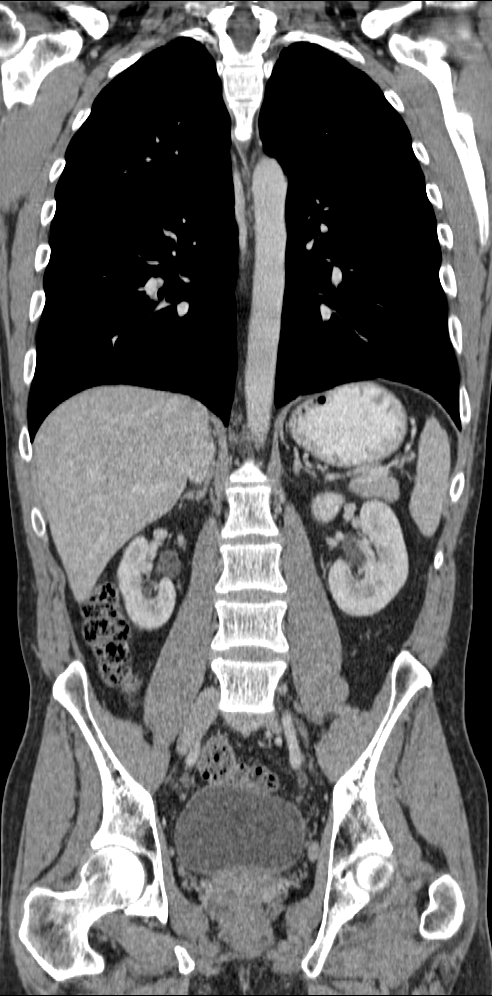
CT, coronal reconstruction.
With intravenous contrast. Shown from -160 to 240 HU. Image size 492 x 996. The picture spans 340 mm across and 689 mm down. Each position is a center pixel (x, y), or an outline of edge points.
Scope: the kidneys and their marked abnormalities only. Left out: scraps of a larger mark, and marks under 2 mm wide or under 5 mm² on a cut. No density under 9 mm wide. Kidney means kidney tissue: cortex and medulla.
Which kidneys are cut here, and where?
Right kidney tissue: outline (138, 536) (144, 536) (148, 548) (146, 550) (146, 558) (141, 563) (149, 564) (153, 567) (150, 571) (140, 574) (139, 584) (142, 586) (142, 591) (145, 592) (150, 599) (152, 599) (158, 593) (158, 586) (165, 579) (168, 579) (173, 584) (176, 590) (176, 601) (172, 612) (165, 623) (155, 631) (141, 631) (130, 618) (127, 606) (122, 598) (123, 591) (119, 586) (118, 581) (118, 569) (123, 559) (124, 553) (129, 545). Left kidney tissue: in two parts, outline (323, 495) (341, 495) (342, 497) (341, 498) (342, 501) (339, 505) (338, 511) (334, 515) (332, 520) (328, 523) (323, 523) (320, 521) (319, 517) (315, 514) (316, 505) (314, 501) (317, 500) (315, 497) (321, 497) and outline (366, 501) (379, 501) (384, 505) (390, 506) (393, 513) (397, 517) (397, 522) (402, 532) (404, 546) (406, 549) (408, 560) (408, 575) (400, 590) (378, 612) (370, 616) (352, 616) (345, 612) (337, 603) (330, 586) (329, 573) (332, 566) (335, 566) (337, 564) (350, 564) (351, 569) (353, 571) (353, 578) (363, 579) (363, 566) (367, 560) (372, 560) (379, 556) (380, 552) (377, 546) (369, 540) (363, 533) (363, 520) (360, 518) (360, 514) (362, 506) (365, 504).
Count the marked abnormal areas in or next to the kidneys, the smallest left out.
None to list on this cut.
The left kidney shows no marked focal lesion here.